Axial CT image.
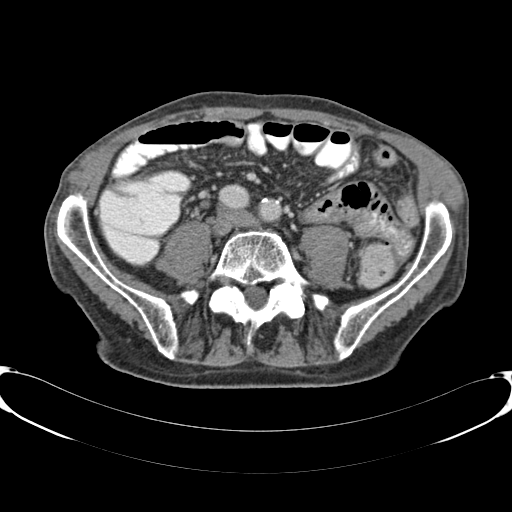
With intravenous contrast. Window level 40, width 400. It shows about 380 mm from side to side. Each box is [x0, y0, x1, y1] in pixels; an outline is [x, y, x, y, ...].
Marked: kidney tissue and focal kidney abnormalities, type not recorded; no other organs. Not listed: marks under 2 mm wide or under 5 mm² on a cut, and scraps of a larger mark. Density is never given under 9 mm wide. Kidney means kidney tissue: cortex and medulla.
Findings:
This slice is roughly 7 cm below the level of the kidneys and shows no kidney.